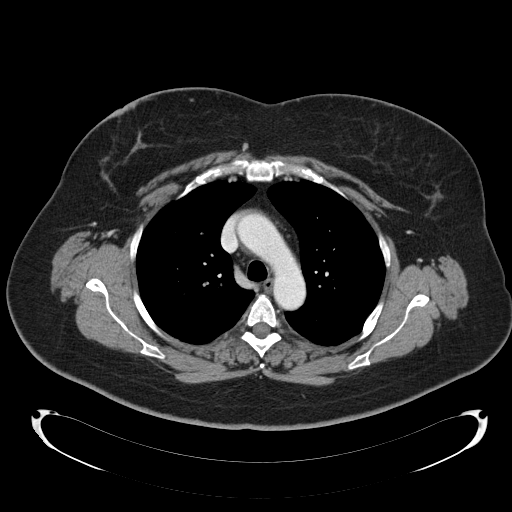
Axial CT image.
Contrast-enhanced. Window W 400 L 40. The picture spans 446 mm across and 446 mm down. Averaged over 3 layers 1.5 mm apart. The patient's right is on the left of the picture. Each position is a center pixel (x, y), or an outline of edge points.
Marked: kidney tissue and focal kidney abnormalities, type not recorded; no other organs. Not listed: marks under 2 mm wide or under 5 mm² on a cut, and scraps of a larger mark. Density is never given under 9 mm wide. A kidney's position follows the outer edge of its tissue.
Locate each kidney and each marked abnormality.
The slice lies above the level of the kidneys, by roughly 19 cm; no kidney tissue is cut.